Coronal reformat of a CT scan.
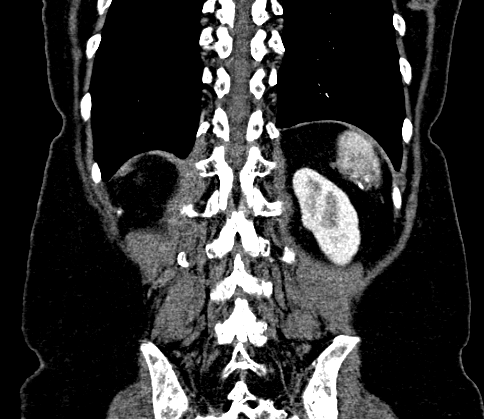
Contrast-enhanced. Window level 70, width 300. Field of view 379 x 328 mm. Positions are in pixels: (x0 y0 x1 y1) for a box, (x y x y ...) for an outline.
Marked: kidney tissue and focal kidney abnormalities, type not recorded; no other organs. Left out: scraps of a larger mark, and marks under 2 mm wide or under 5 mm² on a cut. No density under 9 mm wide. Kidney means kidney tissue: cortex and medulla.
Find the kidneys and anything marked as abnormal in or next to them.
The right kidney is not seen on this cut. Left kidney (293 167 363 266).
No focal abnormality is marked in the left kidney on this image.